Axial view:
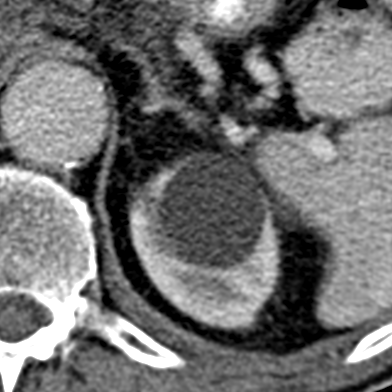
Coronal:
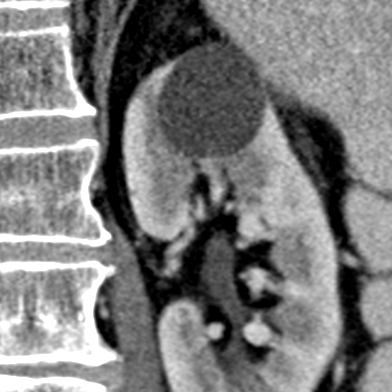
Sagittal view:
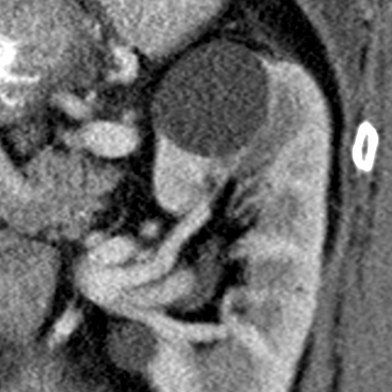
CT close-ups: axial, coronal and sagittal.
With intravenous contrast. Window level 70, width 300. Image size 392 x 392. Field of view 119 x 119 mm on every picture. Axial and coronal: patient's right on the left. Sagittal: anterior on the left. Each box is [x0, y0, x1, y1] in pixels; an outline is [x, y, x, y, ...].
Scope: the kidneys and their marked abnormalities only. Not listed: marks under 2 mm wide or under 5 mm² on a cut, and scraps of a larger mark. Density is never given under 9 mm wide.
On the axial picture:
Left kidney tissue: outline [177, 159, 182, 161, 180, 167, 165, 182, 158, 198, 158, 219, 168, 244, 180, 256, 192, 263, 213, 270, 228, 270, 233, 268, 251, 254, 265, 227, 266, 212, 272, 211, 278, 248, 278, 273, 257, 315, 246, 325, 222, 327, 191, 318, 178, 309, 161, 290, 151, 283, 139, 265, 129, 225, 132, 204, 136, 196, 146, 187, 154, 172], at the level of its upper pole.
- 37 x 33 mm focal abnormality of the left kidney, anterior part, outline [194, 153, 210, 153, 231, 158, 243, 165, 258, 183, 266, 202, 266, 225, 261, 238, 251, 255, 239, 265, 229, 270, 212, 270, 191, 263, 179, 256, 168, 245, 158, 220, 158, 197, 163, 184, 185, 158]; about 5 HU inside, close to water in density, darker than the nearby kidney tissue (about 100 HU).
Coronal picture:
Left kidney tissue: outline [169, 62, 173, 63, 173, 68, 165, 77, 159, 89, 158, 115, 152, 125, 168, 148, 178, 150, 189, 158, 205, 158, 216, 154, 235, 153, 250, 144, 258, 136, 268, 111, 266, 101, 271, 100, 320, 197, 322, 208, 329, 220, 333, 238, 339, 251, 338, 287, 341, 305, 341, 339, 338, 349, 324, 371, 314, 391, 170, 391, 170, 382, 160, 349, 162, 313, 171, 304, 176, 302, 189, 302, 199, 307, 203, 316, 208, 321, 216, 324, 220, 329, 221, 336, 214, 347, 219, 362, 222, 365, 232, 366, 242, 372, 250, 373, 257, 368, 267, 353, 269, 347, 252, 340, 248, 334, 255, 331, 274, 331, 276, 329, 276, 324, 273, 319, 273, 312, 277, 305, 274, 287, 280, 277, 273, 266, 271, 258, 273, 245, 257, 234, 242, 234, 239, 231, 237, 219, 231, 211, 235, 198, 235, 191, 230, 185, 225, 188, 221, 199, 212, 211, 196, 224, 188, 239, 164, 243, 150, 239, 139, 230, 138, 224, 134, 219, 129, 179, 126, 173, 127, 161, 124, 138, 126, 113, 131, 99, 145, 79, 156, 69] (cut off by the picture's edge).
Focal abnormality of the left kidney, upper pole, 37 x 34 mm, outline [204, 41, 219, 41, 235, 47, 247, 57, 265, 89, 268, 113, 256, 140, 237, 153, 218, 154, 207, 158, 188, 158, 176, 150, 165, 147, 162, 139, 152, 129, 152, 124, 158, 113, 158, 90, 164, 77, 172, 69, 178, 57].
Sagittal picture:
Left kidney tissue: outline [261, 54, 300, 67, 317, 79, 323, 103, 334, 129, 322, 252, 322, 279, 321, 287, 317, 294, 312, 328, 297, 364, 289, 391, 156, 391, 148, 377, 142, 372, 145, 366, 153, 361, 156, 352, 155, 342, 151, 337, 151, 331, 164, 332, 177, 329, 192, 329, 215, 321, 225, 308, 237, 309, 241, 306, 236, 299, 236, 293, 243, 286, 246, 275, 242, 246, 253, 222, 244, 215, 229, 213, 226, 211, 226, 207, 231, 202, 241, 199, 243, 196, 242, 188, 258, 180, 264, 173, 259, 169, 225, 171, 221, 176, 221, 186, 213, 198, 214, 211, 207, 219, 193, 222, 169, 209, 154, 198, 152, 175, 153, 133, 154, 131, 160, 131, 174, 146, 201, 156, 229, 155, 238, 149, 256, 142, 261, 135, 262, 127, 269, 113, 270, 79, 259, 57] (cut off by the picture's edge).
Focal abnormality of the left kidney, anterior lower pole, 16 x 15 mm, outline [121, 322, 138, 323, 150, 331, 156, 342, 156, 355, 152, 364, 138, 370, 121, 369, 115, 365, 115, 361, 108, 351, 108, 336, 112, 330, 112, 326].
The left kidney has a focal abnormality of 39 x 34 mm, anterior upper pole, outline [210, 41, 229, 41, 248, 48, 260, 58, 270, 77, 269, 115, 263, 126, 260, 139, 227, 156, 199, 156, 176, 148, 152, 126, 154, 98, 161, 78, 183, 57].
Axial [156, 151, 268, 272], coronal [150, 39, 270, 160] and sagittal [150, 39, 272, 158] show the same focal abnormality: left kidney, anterior upper pole, transverse 35 mm, AP 36 mm, craniocaudal 35 mm.